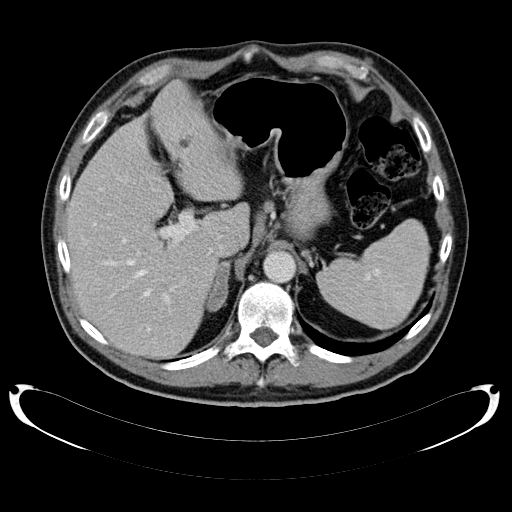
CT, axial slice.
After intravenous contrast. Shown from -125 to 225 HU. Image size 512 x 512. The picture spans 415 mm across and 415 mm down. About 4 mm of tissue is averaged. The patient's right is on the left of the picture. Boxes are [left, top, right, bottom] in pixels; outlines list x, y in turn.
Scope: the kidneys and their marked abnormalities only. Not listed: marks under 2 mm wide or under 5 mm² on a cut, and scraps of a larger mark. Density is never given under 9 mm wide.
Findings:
The slice lies above the level of the kidneys, by less than 3 cm; no kidney tissue is cut.